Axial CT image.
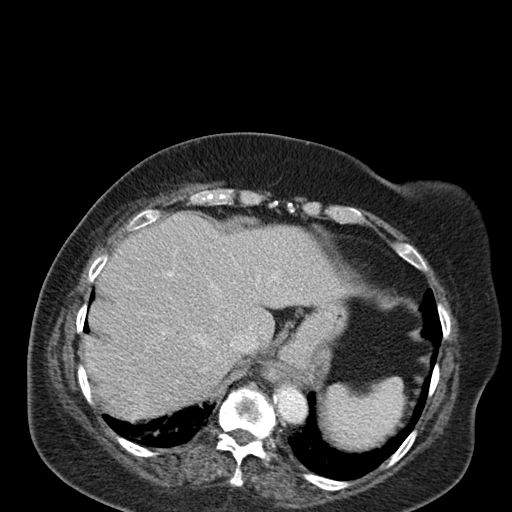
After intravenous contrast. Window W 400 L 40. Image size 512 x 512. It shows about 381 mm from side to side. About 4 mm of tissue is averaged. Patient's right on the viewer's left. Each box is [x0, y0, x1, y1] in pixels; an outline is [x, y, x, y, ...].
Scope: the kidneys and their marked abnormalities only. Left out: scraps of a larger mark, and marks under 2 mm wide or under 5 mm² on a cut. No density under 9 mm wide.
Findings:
This slice is roughly 3 cm above the level of the kidneys and shows no kidney.